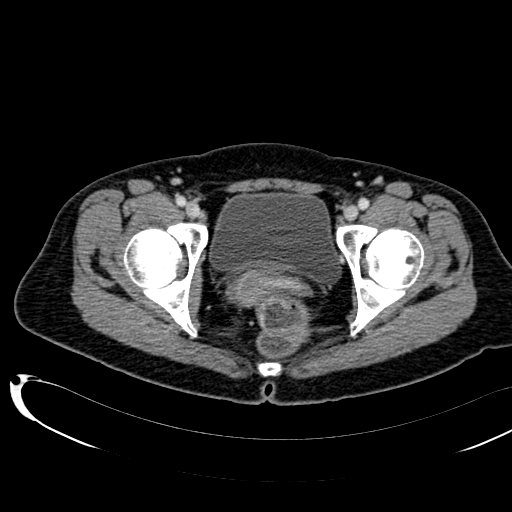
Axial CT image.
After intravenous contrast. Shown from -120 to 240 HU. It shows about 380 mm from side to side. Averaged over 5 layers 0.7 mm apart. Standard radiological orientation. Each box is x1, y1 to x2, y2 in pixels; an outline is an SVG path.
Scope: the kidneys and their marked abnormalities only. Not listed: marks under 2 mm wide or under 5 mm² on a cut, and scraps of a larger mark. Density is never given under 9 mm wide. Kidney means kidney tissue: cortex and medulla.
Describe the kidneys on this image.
The slice lies below the level of the kidneys, by about 16 cm; no kidney tissue is cut.